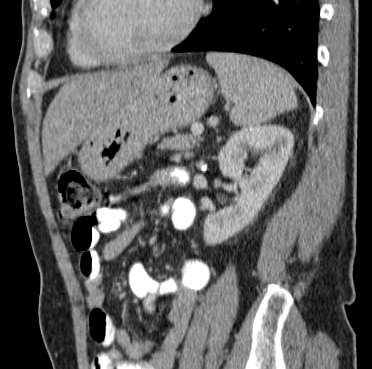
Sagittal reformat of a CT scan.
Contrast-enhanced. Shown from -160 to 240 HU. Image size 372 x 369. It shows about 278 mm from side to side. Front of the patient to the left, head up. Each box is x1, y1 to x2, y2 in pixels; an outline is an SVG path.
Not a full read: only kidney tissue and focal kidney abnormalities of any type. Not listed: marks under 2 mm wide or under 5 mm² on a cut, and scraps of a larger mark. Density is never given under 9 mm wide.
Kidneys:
Left kidney tissue: outline M260 124H272L274 126H282L289 130L294 137V148L292 154L289 157L282 174L272 189L270 195L261 206L257 216L245 227L217 245H209L204 239V221L206 215L217 213L225 207L234 206L235 201L239 199L240 194V188L238 184L223 176L222 170L220 168L218 154L236 132L247 126H258Z.
No focal abnormality is marked in the left kidney on this image.